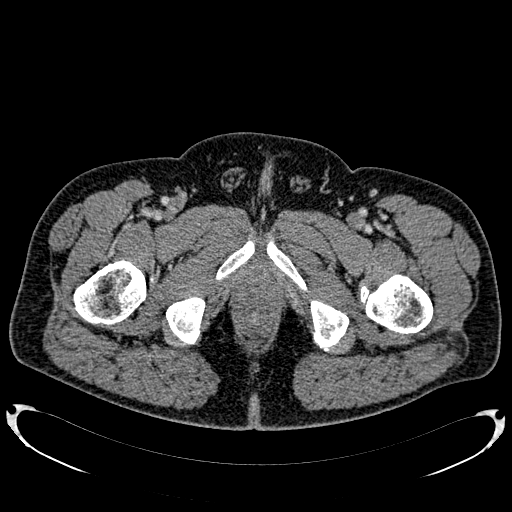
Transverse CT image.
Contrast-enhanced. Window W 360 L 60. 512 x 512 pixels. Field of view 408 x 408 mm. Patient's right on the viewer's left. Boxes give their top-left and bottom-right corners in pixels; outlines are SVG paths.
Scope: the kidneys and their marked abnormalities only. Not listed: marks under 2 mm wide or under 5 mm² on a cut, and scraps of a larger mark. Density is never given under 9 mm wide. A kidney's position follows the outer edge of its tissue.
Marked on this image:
No kidney is on this slice, which lies roughly 19 cm below the level of the kidneys.